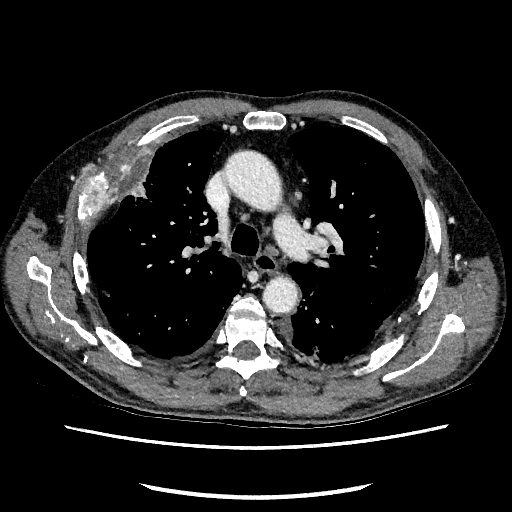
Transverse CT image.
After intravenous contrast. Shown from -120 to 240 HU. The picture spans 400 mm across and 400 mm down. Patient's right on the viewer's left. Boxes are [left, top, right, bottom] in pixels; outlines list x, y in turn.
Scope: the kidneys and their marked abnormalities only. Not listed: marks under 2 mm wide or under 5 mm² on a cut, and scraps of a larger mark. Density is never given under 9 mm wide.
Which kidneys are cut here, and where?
The slice lies above the level of the kidneys, by about 15 cm; no kidney tissue is cut.
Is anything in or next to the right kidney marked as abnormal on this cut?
No.
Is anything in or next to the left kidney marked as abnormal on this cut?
No.